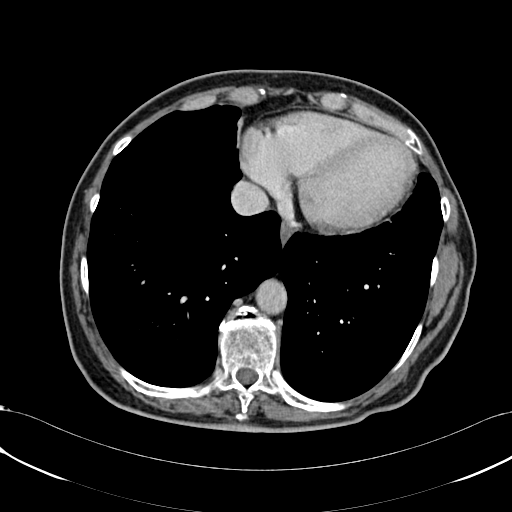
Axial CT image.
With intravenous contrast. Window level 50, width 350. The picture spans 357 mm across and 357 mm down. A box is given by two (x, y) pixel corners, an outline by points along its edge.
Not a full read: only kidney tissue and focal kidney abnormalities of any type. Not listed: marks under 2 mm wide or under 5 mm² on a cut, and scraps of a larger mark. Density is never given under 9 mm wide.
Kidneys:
The slice lies above the level of the kidneys, by about 9 cm; no kidney tissue is cut.